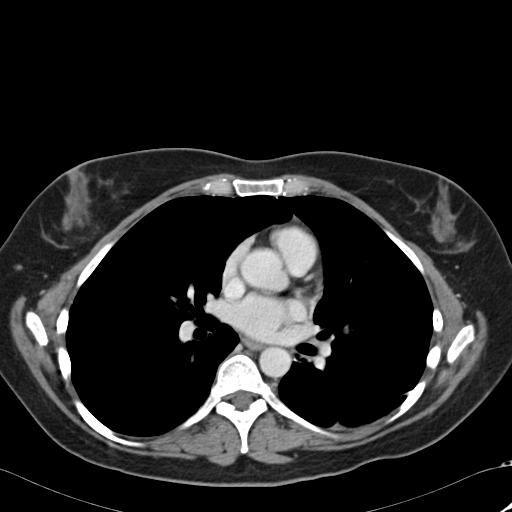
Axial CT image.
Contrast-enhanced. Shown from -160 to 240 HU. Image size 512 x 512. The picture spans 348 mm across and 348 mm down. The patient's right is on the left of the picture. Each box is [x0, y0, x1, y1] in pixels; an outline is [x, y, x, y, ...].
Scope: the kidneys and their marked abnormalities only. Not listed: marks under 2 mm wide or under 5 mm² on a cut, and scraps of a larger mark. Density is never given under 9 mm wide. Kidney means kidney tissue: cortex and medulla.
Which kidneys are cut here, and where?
This slice is about 12 cm above the level of the kidneys and shows no kidney.
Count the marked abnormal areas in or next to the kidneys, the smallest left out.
None.